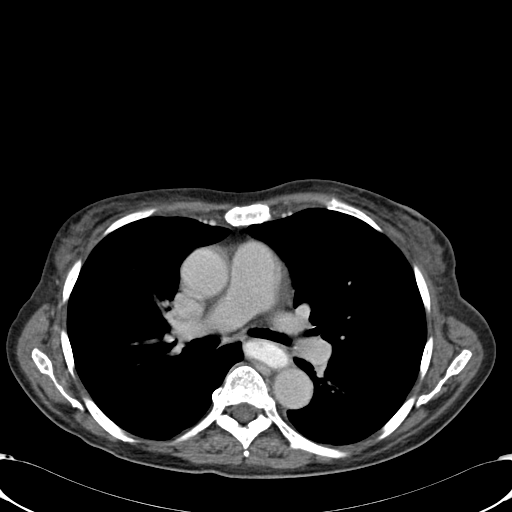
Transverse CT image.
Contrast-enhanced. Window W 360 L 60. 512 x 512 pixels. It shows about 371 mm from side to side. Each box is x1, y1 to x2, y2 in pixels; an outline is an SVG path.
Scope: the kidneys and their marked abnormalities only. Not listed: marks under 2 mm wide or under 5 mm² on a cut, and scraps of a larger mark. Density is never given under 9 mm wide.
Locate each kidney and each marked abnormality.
The slice lies above the level of the kidneys, by about 18 cm; no kidney tissue is cut.